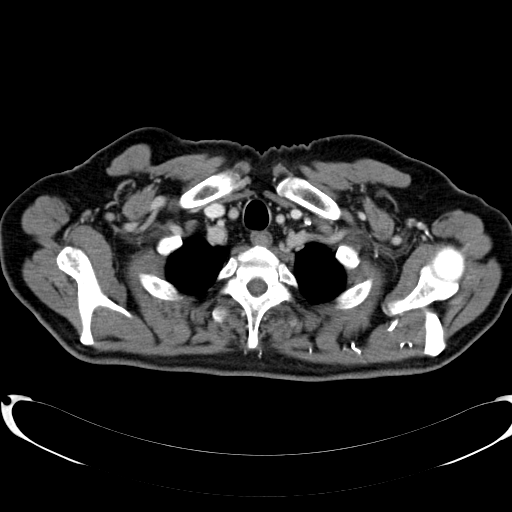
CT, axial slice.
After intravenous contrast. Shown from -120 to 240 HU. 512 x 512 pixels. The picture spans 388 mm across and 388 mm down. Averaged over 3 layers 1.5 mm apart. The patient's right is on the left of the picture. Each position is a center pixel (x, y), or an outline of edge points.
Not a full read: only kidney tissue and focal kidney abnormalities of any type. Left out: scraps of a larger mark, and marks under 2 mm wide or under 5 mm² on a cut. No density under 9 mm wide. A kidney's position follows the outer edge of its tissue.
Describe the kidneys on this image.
This slice is about 28 cm above the level of the kidneys and shows no kidney.